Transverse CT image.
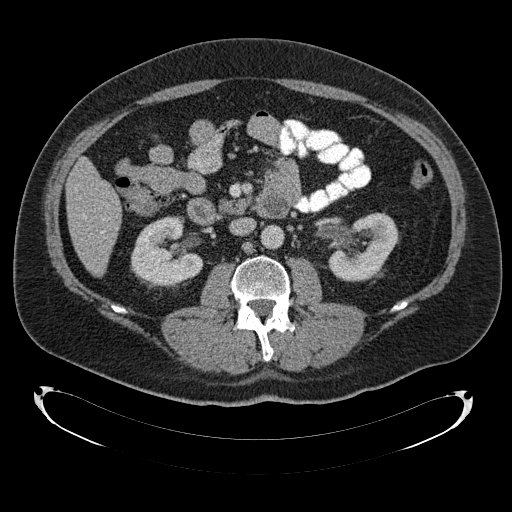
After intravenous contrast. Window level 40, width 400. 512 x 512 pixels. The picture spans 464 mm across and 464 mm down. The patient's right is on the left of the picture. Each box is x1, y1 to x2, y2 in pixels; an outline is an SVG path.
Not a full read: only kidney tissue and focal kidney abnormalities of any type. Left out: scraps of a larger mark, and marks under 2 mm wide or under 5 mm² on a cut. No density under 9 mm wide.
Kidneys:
Right kidney tissue: outline M172 216H179L182 218L183 233L177 240H172L169 238L165 239L160 245V246L167 249L172 259L179 260L187 254H194L202 259L203 266L196 277L189 278L183 282L171 286H158L140 279L133 271V249L136 245L141 232L145 228L159 219Z, at the level of its interpolar region. Left kidney tissue: outline M374 213H383L394 222L397 226L398 232L397 242L390 251L383 265L375 275L364 281H345L339 278L333 272L330 267V256L336 251H343L349 257H355L359 253L364 251L371 241L373 234L370 230L361 231L353 229V222Z.
No abnormality is recorded in either kidney on this cut.